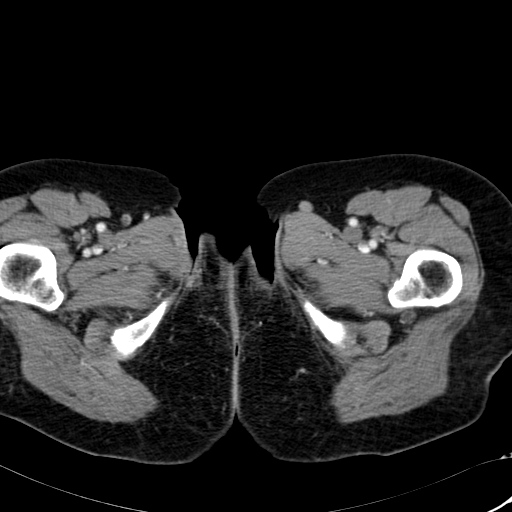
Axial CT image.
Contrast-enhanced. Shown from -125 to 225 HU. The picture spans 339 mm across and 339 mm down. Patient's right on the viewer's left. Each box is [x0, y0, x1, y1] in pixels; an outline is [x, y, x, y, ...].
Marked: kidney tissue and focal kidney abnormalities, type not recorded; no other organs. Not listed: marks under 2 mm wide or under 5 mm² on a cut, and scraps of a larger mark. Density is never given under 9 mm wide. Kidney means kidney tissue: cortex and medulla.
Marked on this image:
No kidney is on this slice, which lies about 23 cm below the level of the kidney.